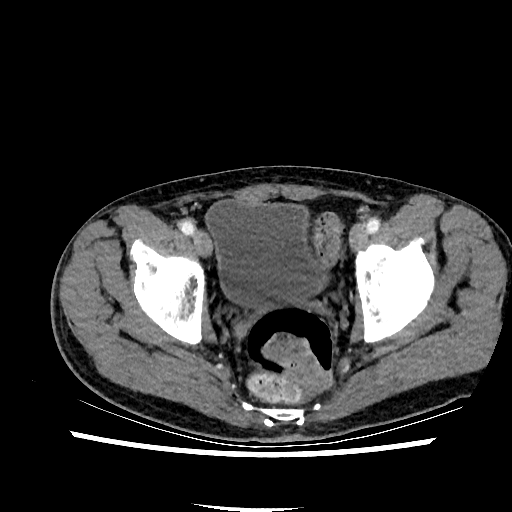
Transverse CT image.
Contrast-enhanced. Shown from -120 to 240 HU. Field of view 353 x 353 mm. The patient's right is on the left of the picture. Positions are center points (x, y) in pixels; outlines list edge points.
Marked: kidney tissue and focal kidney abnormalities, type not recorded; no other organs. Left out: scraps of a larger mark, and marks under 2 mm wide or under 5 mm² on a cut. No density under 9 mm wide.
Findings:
No kidney is on this slice, which lies roughly 16 cm below the level of the kidneys.